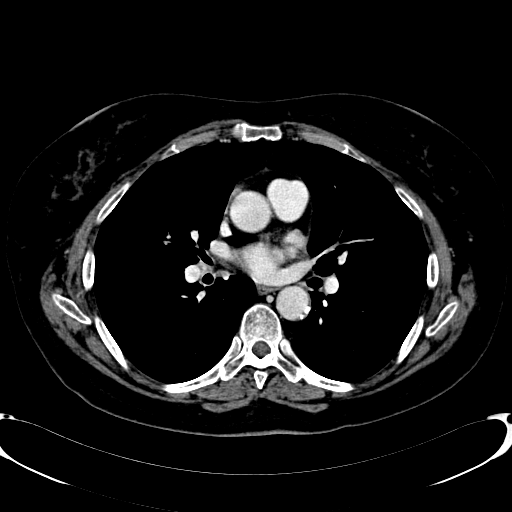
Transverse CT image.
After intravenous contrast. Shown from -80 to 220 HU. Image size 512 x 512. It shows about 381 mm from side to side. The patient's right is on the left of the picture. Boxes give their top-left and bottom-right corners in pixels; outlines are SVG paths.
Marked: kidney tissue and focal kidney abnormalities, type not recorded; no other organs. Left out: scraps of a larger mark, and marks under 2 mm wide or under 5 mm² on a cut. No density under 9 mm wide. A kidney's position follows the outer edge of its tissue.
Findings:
The slice lies above the level of the kidney, by about 12 cm; no kidney tissue is cut.